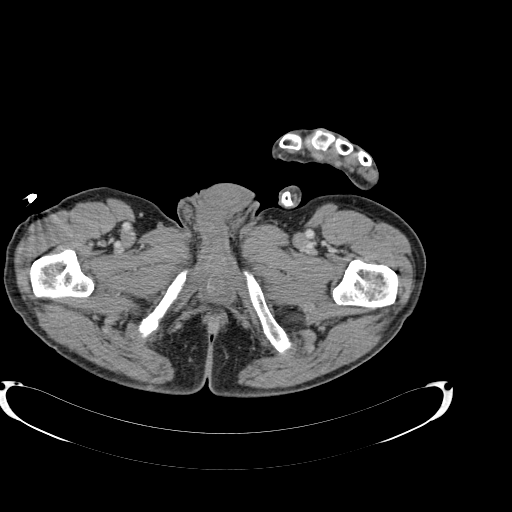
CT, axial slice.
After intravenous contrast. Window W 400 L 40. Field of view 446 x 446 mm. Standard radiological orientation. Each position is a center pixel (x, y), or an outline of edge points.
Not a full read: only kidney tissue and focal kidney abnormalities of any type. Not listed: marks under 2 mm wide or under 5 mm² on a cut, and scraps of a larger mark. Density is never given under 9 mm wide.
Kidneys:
This slice is roughly 23 cm below the level of the kidneys and shows no kidney.